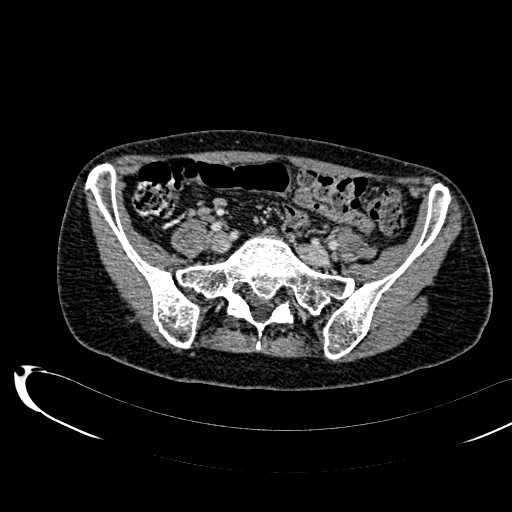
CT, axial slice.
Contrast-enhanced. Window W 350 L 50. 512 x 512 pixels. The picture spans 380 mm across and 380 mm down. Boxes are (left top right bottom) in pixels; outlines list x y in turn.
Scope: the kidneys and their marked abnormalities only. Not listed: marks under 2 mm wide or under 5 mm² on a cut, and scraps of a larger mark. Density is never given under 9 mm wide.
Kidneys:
This slice is roughly 9 cm below the level of the kidneys and shows no kidney.